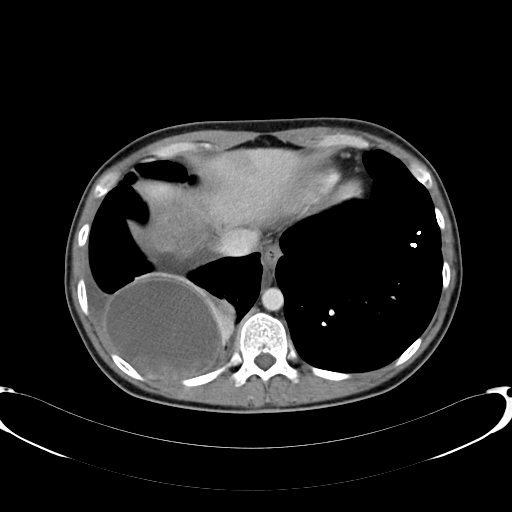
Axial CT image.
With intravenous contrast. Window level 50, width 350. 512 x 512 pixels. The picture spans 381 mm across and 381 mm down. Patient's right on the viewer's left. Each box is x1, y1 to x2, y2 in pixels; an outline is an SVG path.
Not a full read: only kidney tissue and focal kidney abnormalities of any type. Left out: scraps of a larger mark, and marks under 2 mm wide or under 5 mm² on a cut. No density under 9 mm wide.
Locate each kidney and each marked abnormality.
The slice lies above the level of the kidneys, by about 3 cm; no kidney tissue is cut.